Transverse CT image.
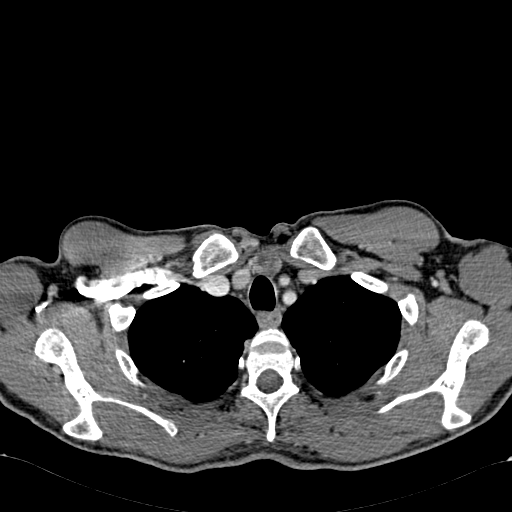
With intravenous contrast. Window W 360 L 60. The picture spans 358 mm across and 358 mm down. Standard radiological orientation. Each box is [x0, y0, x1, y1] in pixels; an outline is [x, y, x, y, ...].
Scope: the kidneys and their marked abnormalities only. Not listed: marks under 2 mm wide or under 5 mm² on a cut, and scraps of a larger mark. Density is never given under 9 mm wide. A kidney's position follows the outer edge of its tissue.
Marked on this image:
The slice lies above the level of the kidney, by about 24 cm; no kidney tissue is cut.